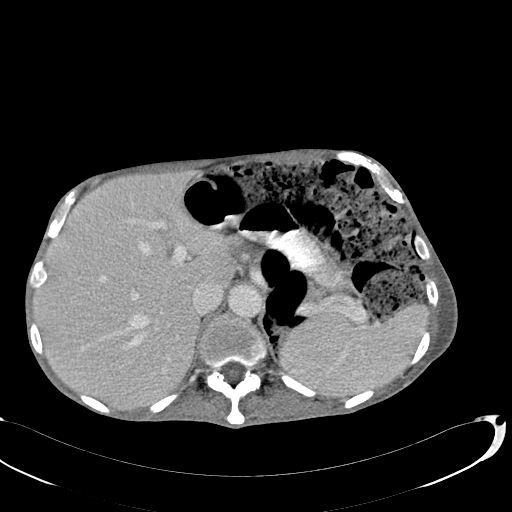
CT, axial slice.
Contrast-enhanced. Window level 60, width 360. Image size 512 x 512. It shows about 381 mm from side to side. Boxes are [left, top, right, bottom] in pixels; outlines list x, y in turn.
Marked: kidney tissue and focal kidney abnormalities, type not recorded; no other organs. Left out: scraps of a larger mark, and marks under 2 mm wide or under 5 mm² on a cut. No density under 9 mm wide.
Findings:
This slice is about 4 cm above the level of the kidney and shows no kidney.